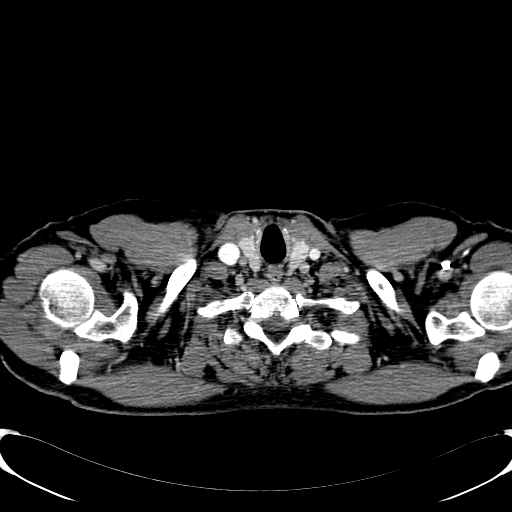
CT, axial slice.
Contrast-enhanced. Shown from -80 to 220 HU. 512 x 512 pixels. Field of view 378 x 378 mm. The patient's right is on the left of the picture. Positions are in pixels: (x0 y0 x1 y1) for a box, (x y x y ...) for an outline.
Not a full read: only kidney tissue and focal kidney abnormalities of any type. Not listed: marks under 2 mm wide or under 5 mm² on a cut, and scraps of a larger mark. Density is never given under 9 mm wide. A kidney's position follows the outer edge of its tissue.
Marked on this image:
This slice is roughly 30 cm above the level of the kidney and shows no kidney.